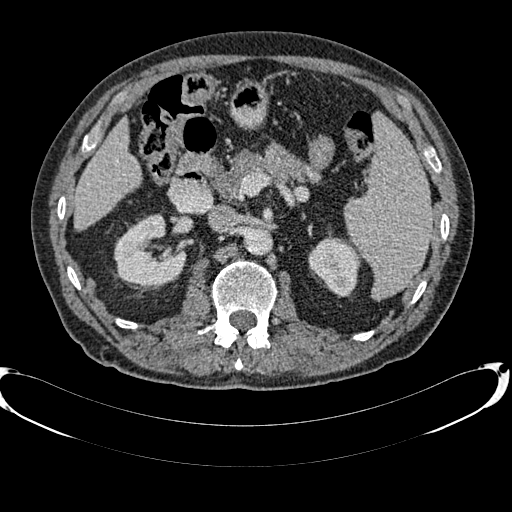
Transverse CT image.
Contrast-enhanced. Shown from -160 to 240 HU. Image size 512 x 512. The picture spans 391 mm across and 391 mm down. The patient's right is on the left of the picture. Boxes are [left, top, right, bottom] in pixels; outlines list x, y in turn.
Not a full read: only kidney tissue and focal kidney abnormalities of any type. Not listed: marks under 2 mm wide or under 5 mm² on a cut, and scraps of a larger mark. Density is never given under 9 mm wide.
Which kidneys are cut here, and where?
Right kidney [113, 213, 188, 289], at the level of its mid portion. The left renal parenchyma is at [307, 235, 362, 298]; the slice crosses its upper pole.
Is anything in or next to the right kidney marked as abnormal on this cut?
No. No focal abnormality is marked in the right kidney on this image.
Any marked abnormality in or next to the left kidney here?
No. The left kidney shows no marked abnormality here.